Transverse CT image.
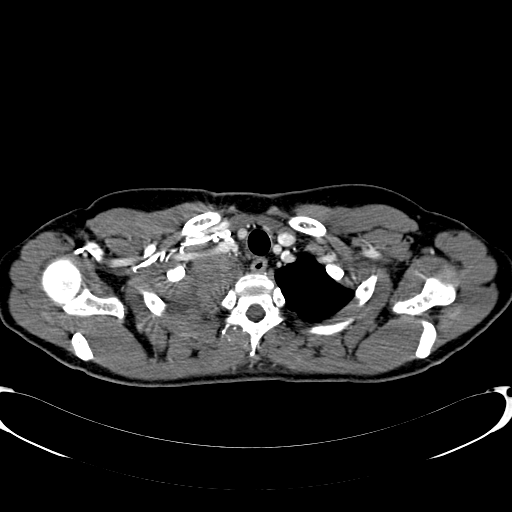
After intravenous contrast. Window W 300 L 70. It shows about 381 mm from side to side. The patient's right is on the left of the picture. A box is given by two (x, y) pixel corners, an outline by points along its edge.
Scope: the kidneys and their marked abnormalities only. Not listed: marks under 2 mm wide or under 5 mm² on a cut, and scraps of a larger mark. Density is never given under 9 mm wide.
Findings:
No kidney is on this slice, which lies roughly 24 cm above the level of the kidneys.